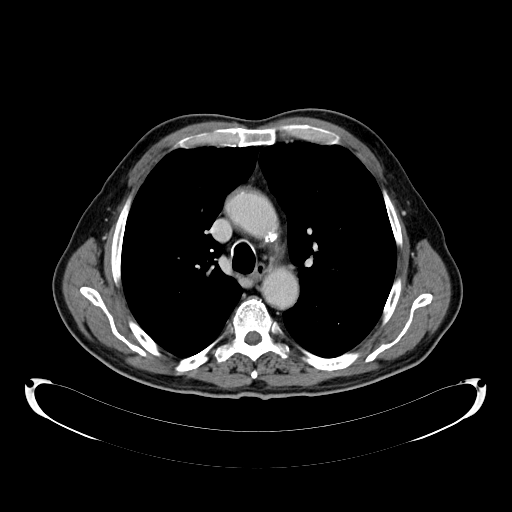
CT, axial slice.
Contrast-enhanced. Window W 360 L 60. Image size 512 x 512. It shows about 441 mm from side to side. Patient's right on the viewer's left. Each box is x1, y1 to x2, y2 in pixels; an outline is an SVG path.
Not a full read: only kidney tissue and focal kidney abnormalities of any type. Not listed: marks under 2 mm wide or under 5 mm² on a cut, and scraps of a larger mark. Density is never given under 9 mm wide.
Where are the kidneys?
The slice lies above the level of the kidneys, by roughly 18 cm; no kidney tissue is cut.
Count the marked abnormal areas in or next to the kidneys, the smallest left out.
None.